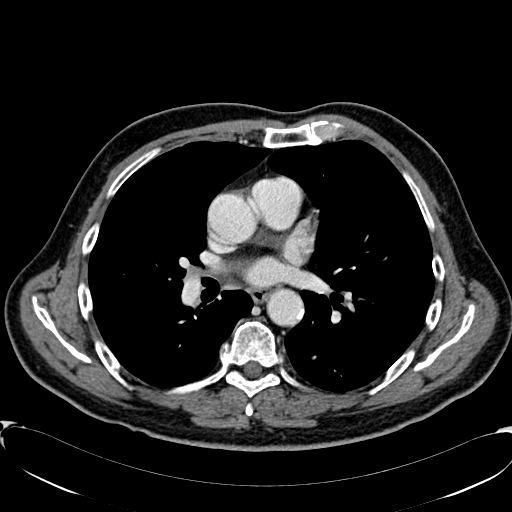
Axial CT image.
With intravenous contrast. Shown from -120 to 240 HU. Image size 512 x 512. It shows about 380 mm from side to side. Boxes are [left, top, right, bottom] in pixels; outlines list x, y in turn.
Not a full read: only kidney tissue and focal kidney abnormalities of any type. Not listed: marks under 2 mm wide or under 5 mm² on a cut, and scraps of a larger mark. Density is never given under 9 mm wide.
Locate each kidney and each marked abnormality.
The slice lies above the level of the kidney, by roughly 13 cm; no kidney tissue is cut.